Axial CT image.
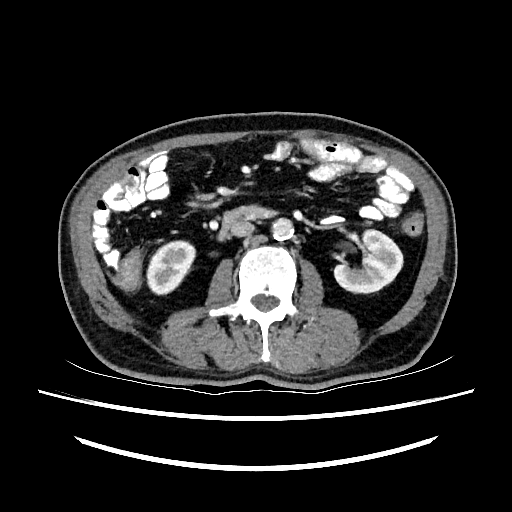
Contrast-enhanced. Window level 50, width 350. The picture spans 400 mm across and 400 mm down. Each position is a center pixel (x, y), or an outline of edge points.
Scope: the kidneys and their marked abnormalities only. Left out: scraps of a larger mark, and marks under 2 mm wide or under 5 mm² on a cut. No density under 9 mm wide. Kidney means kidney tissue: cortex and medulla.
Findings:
Right kidney tissue: outline (175, 241) (187, 242) (195, 249) (193, 262) (186, 275) (173, 290) (166, 294) (154, 292) (150, 288) (150, 285) (147, 281) (148, 269) (152, 257) (165, 245), at the level of its lower third. Left kidney tissue: outline (370, 229) (378, 230) (387, 235) (399, 246) (403, 254) (403, 268) (389, 285) (385, 286) (381, 291) (377, 293) (361, 294) (344, 290) (339, 286) (336, 281) (334, 277) (334, 270) (339, 265) (350, 265) (359, 268) (362, 268) (364, 266) (362, 263) (364, 257) (372, 253) (365, 249) (362, 240) (362, 234); the slice crosses its middle third.
No lesion is recorded in either kidney on this cut.